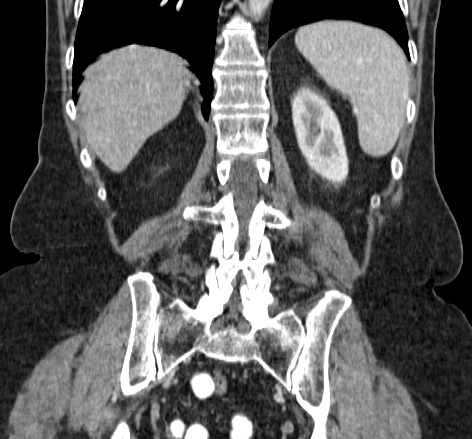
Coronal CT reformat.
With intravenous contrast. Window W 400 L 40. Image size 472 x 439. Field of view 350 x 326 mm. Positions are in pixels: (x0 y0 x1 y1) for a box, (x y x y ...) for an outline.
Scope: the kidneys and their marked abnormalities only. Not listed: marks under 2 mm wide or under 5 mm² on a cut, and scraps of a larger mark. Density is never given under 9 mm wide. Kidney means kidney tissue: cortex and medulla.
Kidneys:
No right kidney on this image. Left kidney tissue: (290 85 351 186).
The left kidney shows no marked abnormality here.